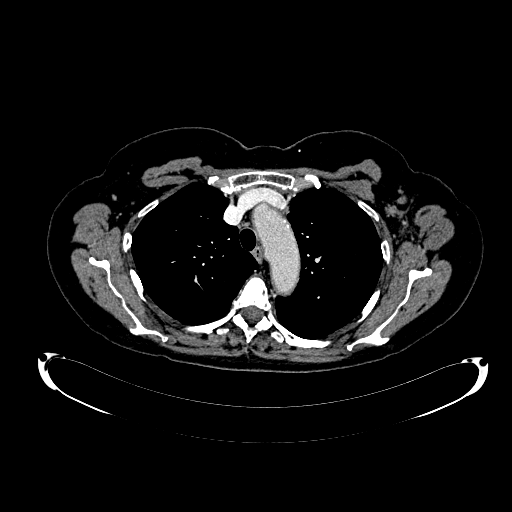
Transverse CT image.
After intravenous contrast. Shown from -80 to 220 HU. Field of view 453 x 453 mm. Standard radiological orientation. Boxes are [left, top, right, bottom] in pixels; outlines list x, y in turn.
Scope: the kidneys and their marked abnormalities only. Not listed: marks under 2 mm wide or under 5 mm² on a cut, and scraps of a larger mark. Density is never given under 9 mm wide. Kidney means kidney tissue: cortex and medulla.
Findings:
The slice lies above the level of the kidneys, by roughly 21 cm; no kidney tissue is cut.